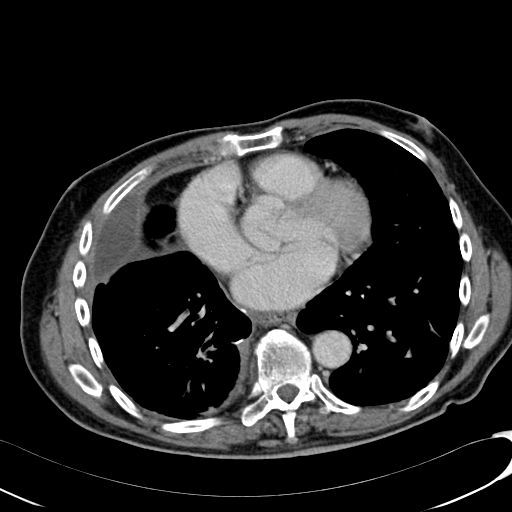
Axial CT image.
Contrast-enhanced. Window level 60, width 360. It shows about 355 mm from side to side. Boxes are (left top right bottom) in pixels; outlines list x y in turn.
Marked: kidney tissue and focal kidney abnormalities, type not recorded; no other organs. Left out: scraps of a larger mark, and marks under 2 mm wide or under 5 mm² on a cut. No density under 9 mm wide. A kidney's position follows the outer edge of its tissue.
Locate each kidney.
No kidney is on this slice, which lies about 9 cm above the level of the kidneys.
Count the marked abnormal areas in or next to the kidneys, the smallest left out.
None.